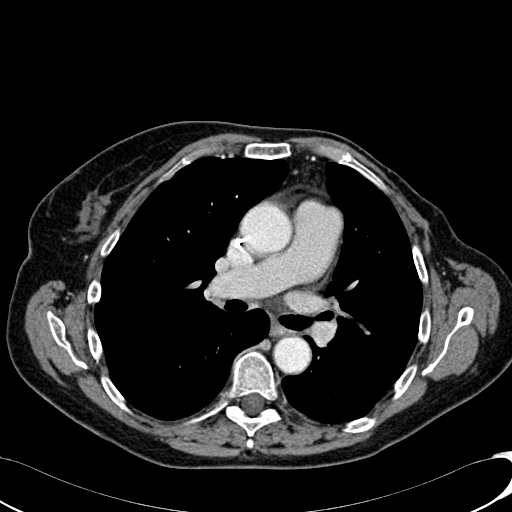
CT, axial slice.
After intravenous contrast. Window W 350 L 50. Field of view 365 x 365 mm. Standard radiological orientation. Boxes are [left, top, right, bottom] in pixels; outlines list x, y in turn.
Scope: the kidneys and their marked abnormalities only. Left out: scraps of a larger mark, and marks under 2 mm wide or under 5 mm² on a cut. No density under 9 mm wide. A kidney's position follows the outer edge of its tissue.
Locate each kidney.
This slice is about 12 cm above the level of the kidneys and shows no kidney.
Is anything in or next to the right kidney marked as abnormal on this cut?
No.
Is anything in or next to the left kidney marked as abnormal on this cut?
No.